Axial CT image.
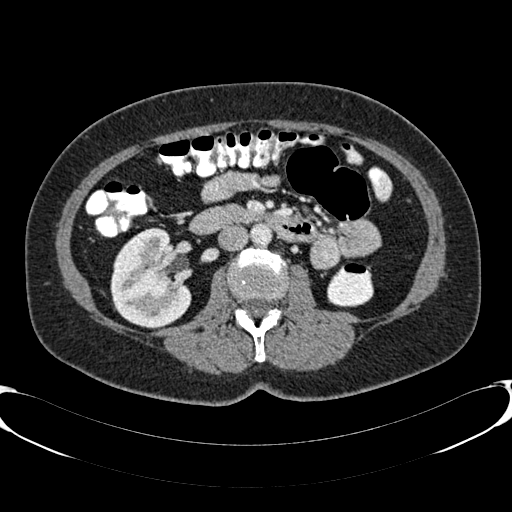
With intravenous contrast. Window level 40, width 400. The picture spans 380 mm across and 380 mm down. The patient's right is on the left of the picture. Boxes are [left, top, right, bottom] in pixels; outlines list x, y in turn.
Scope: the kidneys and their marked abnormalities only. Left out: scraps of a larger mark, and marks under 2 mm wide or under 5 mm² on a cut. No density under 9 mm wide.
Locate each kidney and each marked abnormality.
Right kidney tissue: outline [153, 228, 159, 228, 167, 231, 170, 235, 170, 241, 166, 250, 162, 251, 164, 252, 163, 256, 150, 269, 166, 275, 173, 283, 180, 283, 189, 287, 192, 293, 193, 301, 187, 311, 174, 322, 159, 328, 147, 328, 134, 325, 122, 318, 117, 313, 111, 295, 111, 273, 116, 256, 122, 246, 134, 236], cut through its interpolar region. The left kidney is absent.
No focal abnormality is marked in the right kidney on this image.